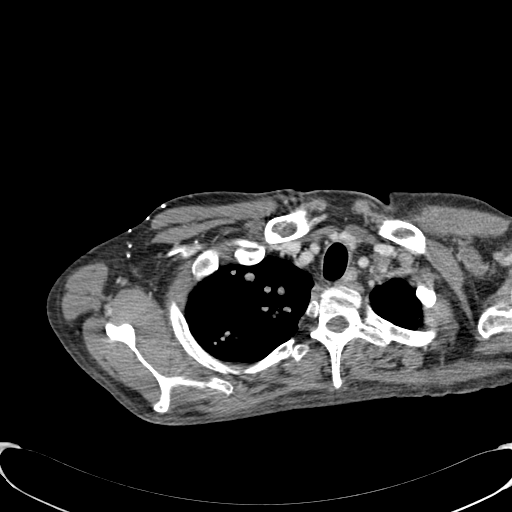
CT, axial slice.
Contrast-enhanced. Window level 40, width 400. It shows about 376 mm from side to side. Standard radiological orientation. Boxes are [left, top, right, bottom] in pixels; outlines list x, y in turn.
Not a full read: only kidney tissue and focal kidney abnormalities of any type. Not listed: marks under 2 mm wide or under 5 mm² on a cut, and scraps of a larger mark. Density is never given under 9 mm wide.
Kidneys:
This slice is about 24 cm above the level of the kidneys and shows no kidney.